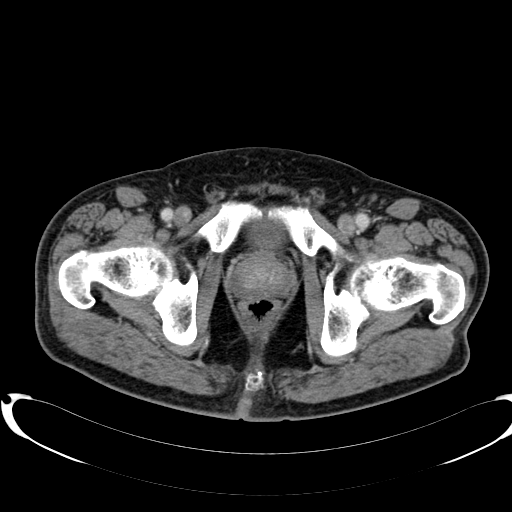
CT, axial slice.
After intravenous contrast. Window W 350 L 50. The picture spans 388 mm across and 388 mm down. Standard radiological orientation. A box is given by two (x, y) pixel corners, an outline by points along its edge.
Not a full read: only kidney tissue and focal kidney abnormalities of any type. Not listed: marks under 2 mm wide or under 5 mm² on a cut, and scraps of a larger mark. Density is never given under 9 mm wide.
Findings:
No kidney is on this slice, which lies roughly 17 cm below the level of the kidneys.